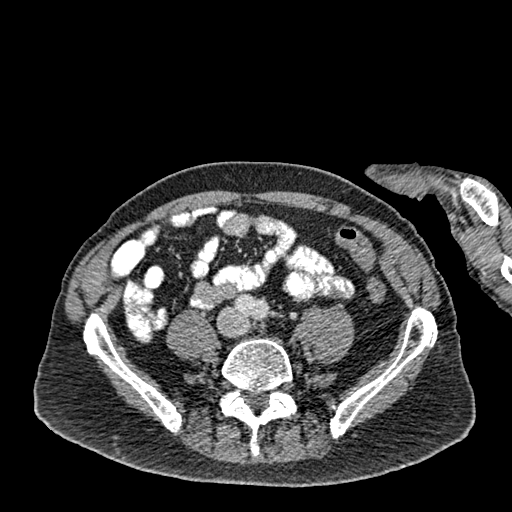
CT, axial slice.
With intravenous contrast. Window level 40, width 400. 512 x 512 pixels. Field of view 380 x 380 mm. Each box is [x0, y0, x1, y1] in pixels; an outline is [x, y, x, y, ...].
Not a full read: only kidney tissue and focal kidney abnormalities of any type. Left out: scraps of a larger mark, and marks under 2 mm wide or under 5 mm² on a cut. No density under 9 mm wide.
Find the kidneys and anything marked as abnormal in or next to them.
The slice lies below the level of the kidney, by roughly 3 cm; no kidney tissue is cut.